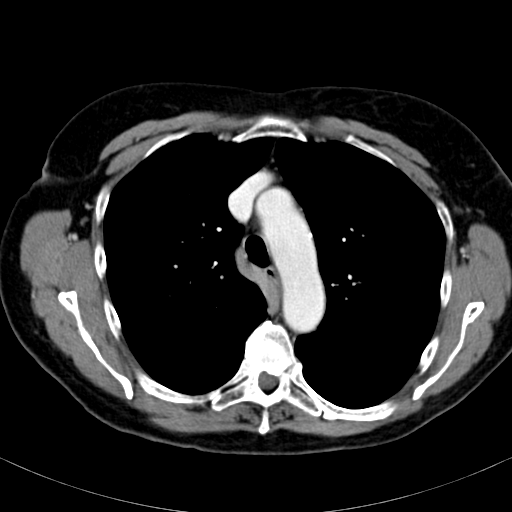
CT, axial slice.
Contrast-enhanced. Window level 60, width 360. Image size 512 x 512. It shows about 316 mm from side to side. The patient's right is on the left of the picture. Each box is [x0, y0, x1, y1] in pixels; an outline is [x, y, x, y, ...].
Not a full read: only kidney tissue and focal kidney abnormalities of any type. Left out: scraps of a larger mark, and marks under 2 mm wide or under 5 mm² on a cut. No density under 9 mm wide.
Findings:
The slice lies above the level of the kidneys, by roughly 12 cm; no kidney tissue is cut.